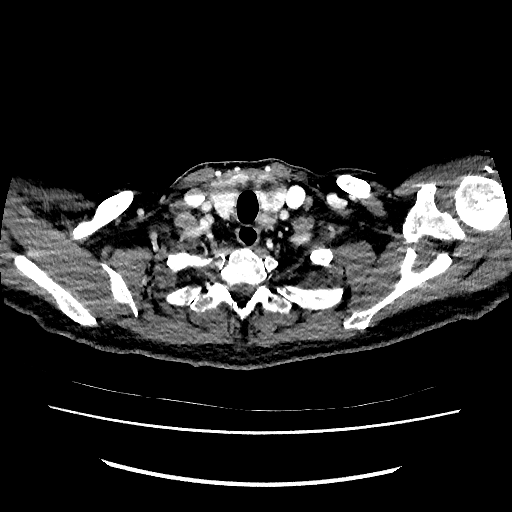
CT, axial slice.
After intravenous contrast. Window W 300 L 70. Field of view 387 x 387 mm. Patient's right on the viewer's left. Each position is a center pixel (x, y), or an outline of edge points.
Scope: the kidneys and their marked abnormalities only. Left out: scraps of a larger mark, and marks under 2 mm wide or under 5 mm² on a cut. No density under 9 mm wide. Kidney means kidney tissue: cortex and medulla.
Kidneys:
No kidney is on this slice, which lies roughly 28 cm above the level of the kidney.